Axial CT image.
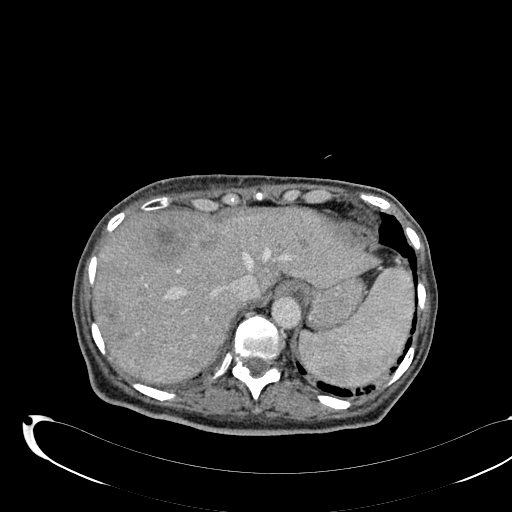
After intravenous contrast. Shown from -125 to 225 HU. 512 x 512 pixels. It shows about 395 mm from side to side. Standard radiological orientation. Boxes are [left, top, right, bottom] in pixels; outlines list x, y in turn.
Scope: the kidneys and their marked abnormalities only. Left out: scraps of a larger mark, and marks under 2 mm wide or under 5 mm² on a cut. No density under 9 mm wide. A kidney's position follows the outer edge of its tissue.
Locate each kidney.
The slice lies above the level of the kidneys, by less than 3 cm; no kidney tissue is cut.
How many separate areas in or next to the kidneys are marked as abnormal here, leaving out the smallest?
None.